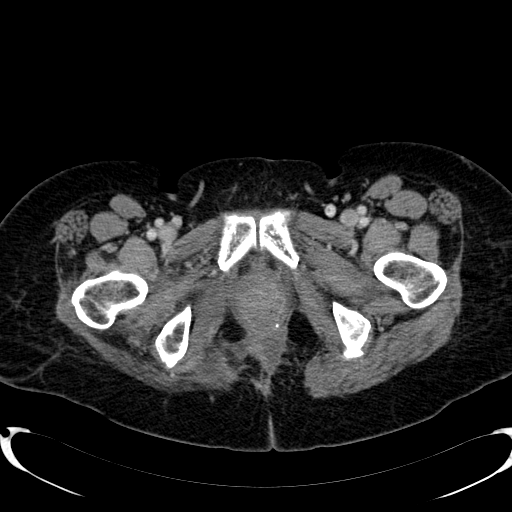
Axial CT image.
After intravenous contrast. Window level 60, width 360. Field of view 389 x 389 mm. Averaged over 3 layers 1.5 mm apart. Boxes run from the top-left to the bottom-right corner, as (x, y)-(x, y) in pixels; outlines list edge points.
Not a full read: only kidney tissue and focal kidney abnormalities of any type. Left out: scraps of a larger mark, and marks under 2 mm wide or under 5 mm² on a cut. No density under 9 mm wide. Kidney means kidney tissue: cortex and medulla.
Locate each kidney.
This slice is roughly 21 cm below the level of the kidneys and shows no kidney.
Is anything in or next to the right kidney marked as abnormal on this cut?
No.
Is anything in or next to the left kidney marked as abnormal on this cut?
No.